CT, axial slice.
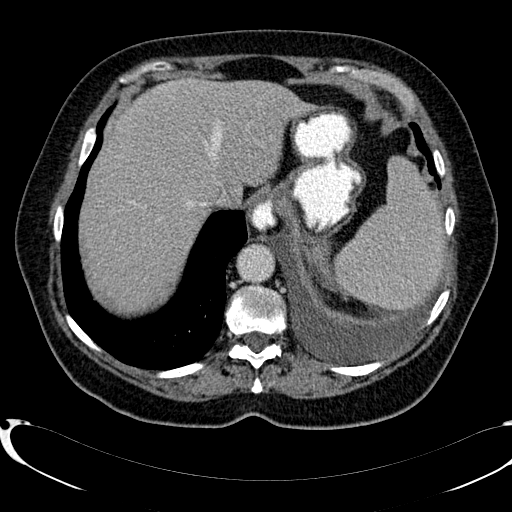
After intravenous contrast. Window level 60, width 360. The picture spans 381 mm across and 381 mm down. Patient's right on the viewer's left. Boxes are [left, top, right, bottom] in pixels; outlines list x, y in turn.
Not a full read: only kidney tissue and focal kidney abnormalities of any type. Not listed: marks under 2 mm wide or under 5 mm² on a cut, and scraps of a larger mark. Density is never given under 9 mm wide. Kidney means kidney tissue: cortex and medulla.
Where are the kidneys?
No right kidney on this image. No left kidney tissue is outlined on this cut, only the mass.
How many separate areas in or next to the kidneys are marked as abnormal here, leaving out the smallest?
One.
3.4 x 1.6 cm mass next to the left kidney, at [308, 239, 334, 284]; more likely adrenal than renal; mean about 50 HU.